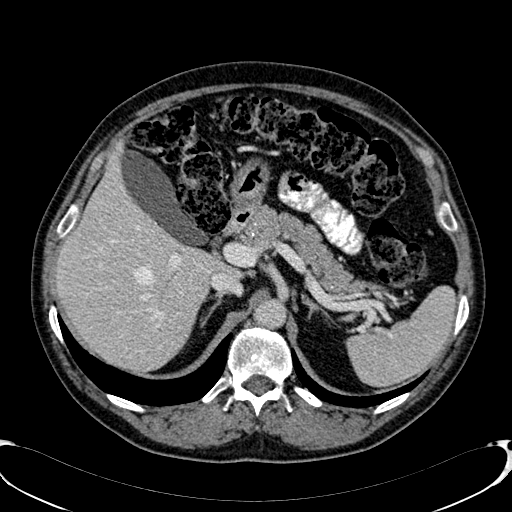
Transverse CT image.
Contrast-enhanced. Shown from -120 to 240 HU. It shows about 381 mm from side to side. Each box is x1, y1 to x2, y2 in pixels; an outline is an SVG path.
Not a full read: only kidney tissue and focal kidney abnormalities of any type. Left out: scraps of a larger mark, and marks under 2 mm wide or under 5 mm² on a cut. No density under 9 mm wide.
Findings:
No kidney is on this slice, which lies less than 3 cm above the level of the kidneys.